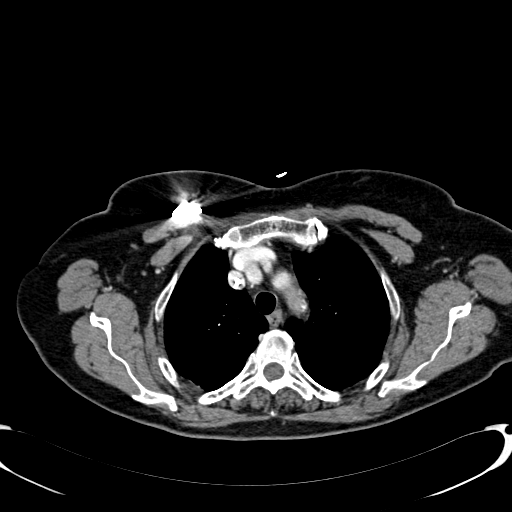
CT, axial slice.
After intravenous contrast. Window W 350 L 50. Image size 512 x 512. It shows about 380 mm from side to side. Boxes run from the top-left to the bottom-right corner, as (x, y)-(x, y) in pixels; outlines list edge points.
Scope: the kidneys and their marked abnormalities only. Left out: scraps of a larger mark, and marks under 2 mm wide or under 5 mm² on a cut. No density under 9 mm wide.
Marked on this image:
No kidney is on this slice, which lies roughly 21 cm above the level of the kidneys.